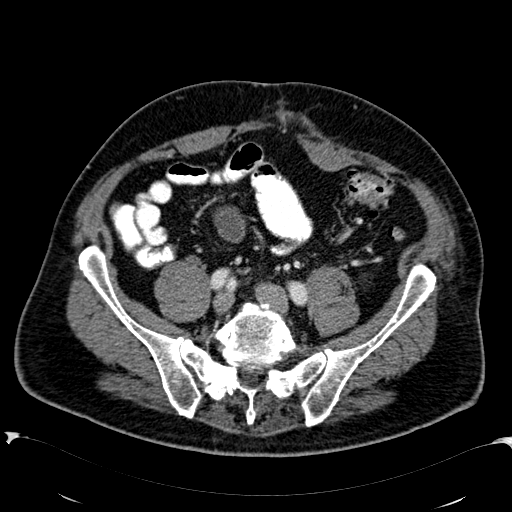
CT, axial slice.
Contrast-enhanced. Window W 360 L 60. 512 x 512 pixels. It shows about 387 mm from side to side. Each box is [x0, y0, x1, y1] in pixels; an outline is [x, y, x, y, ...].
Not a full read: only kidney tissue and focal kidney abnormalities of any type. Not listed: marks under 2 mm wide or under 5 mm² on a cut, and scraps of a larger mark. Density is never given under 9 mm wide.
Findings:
No kidney is on this slice, which lies roughly 7 cm below the level of the kidneys.